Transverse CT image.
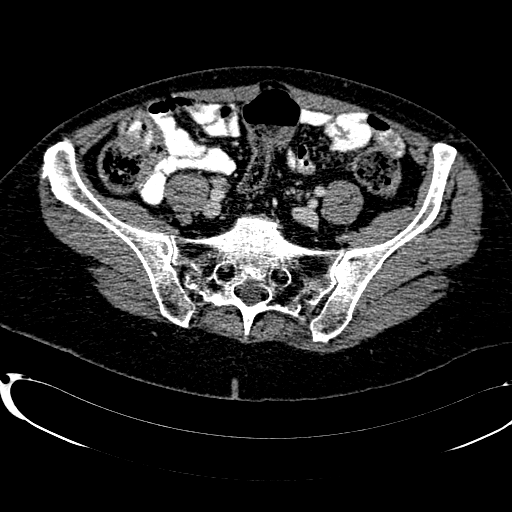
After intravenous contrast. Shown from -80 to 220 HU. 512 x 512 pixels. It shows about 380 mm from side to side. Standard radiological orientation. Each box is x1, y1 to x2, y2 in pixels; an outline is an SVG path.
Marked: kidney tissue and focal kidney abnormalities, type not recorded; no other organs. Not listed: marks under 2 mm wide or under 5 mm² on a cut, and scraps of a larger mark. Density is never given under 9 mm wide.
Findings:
No kidney is on this slice, which lies roughly 4 cm below the level of the kidneys.